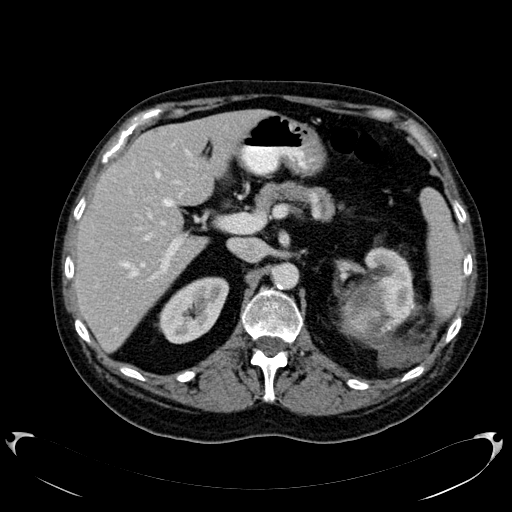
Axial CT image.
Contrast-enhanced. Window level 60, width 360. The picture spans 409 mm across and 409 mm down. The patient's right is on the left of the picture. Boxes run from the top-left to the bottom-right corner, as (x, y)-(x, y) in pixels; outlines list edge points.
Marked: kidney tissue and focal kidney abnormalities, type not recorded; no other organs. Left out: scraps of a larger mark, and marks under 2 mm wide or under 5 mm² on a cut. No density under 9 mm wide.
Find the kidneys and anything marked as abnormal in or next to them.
Right kidney tissue: outline (204, 278) (220, 278) (224, 279) (228, 283) (227, 299) (225, 300) (222, 312) (220, 313) (217, 322) (208, 332) (194, 340) (181, 344) (171, 343) (166, 338) (163, 331) (160, 328) (161, 312) (163, 311) (166, 303) (180, 289) (186, 287) (195, 280), cut through its upper pole. Left kidney tissue: outline (376, 248) (392, 250) (400, 255) (405, 260) (410, 269) (412, 277) (414, 300) (417, 304) (418, 310) (407, 323) (398, 330) (397, 334) (387, 330) (389, 318) (384, 311) (380, 294) (373, 283) (367, 280) (368, 267) (365, 261) (368, 253).
- The left kidney has a focal lesion of 81 by 59 mm, outline (364, 280) (373, 282) (380, 293) (384, 310) (389, 317) (387, 326) (387, 329) (389, 331) (392, 331) (397, 335) (401, 336) (405, 335) (413, 330) (430, 332) (433, 334) (433, 343) (428, 352) (422, 358) (415, 361) (415, 363) (412, 363) (405, 367) (382, 367) (379, 363) (379, 350) (369, 347) (368, 344) (364, 344) (352, 339) (341, 326) (339, 317) (339, 303) (341, 299) (350, 291) (355, 284) (361, 283); about 40 HU inside, hypodense to the adjacent parenchyma (105 HU).
No focal abnormality is marked in the right kidney on this image.